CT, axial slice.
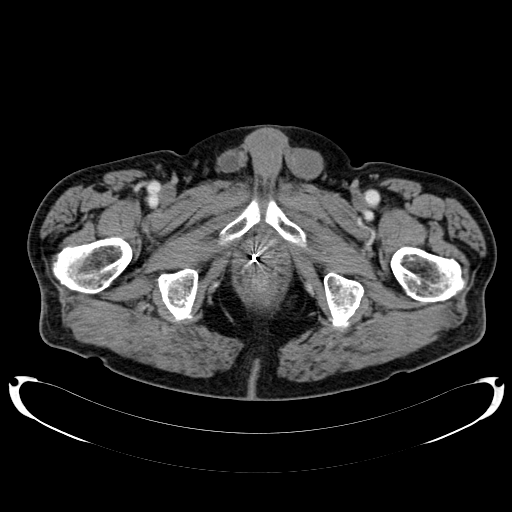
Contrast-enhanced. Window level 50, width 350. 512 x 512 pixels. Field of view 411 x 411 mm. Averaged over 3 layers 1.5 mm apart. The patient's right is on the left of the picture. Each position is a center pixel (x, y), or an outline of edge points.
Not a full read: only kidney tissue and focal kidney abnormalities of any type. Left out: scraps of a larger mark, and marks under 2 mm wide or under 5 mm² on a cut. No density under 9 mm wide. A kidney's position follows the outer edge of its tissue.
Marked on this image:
This slice is about 19 cm below the level of the kidneys and shows no kidney.